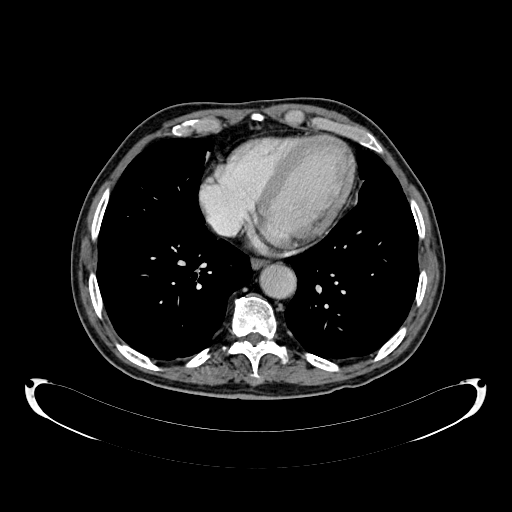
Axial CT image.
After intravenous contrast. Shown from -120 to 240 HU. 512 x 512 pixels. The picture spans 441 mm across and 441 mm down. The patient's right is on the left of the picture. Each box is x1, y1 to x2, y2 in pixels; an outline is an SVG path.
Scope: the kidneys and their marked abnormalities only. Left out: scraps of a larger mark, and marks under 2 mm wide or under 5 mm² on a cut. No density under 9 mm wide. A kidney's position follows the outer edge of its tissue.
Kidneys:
The slice lies above the level of the kidneys, by about 7 cm; no kidney tissue is cut.